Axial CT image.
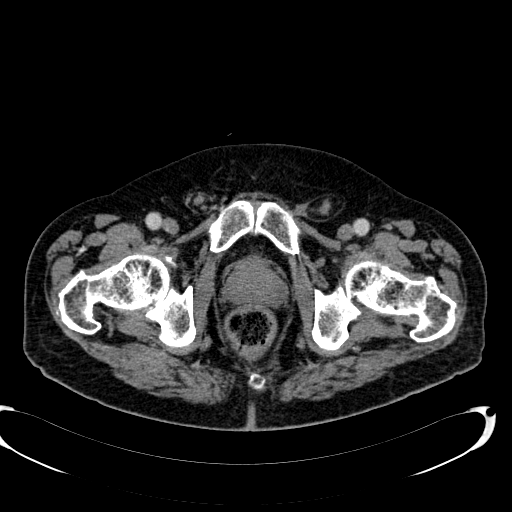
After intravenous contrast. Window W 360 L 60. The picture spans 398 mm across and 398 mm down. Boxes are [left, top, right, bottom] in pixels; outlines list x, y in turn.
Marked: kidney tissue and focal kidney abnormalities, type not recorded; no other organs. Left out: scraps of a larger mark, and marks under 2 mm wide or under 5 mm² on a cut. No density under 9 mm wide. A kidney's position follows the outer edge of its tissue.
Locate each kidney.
The slice lies below the level of the kidneys, by roughly 21 cm; no kidney tissue is cut.
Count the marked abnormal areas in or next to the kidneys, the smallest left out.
None.